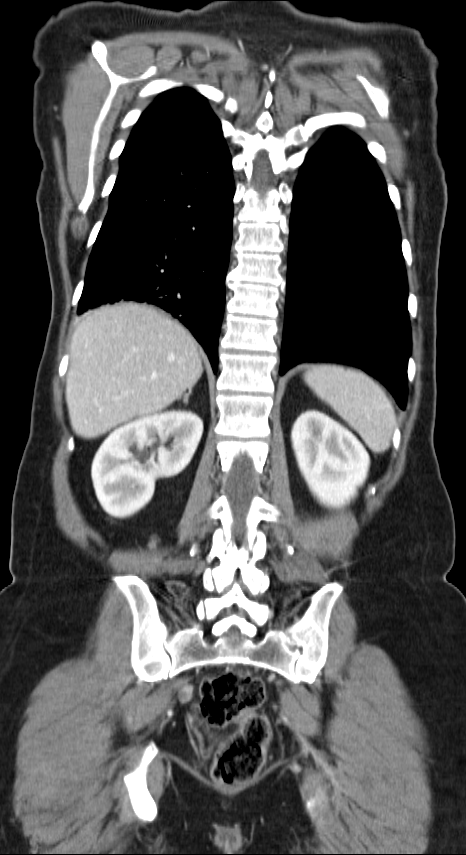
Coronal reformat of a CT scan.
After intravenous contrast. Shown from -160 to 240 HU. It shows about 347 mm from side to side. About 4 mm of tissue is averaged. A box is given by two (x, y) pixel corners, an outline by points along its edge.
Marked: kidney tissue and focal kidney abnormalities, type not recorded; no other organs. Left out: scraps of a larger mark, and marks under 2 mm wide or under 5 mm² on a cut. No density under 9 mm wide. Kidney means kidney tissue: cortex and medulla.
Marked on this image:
Right kidney tissue: (89, 410)-(205, 520). Left kidney (289, 407)-(372, 512).
No focal abnormality is marked in either kidney on this image.